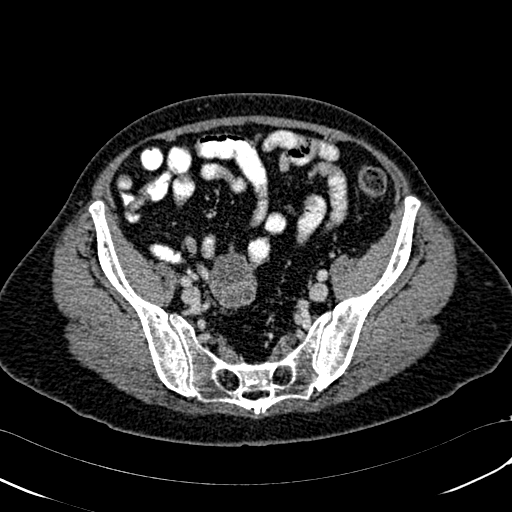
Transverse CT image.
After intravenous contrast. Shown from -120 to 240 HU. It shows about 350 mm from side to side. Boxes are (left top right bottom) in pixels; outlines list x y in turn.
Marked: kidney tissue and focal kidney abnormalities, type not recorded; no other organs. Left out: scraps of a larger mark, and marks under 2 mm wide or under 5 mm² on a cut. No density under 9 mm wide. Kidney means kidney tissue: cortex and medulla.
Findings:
This slice is roughly 8 cm below the level of the kidneys and shows no kidney.